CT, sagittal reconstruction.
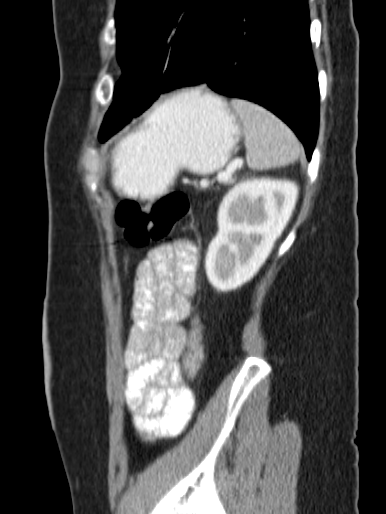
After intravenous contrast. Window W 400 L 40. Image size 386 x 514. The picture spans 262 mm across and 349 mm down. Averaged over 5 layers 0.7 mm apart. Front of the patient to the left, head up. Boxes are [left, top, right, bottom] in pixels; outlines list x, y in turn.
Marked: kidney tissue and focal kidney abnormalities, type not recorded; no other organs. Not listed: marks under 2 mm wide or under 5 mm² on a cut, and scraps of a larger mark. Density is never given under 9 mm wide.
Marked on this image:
Left kidney tissue: [203, 176, 299, 291].
The left kidney shows no marked lesion here.